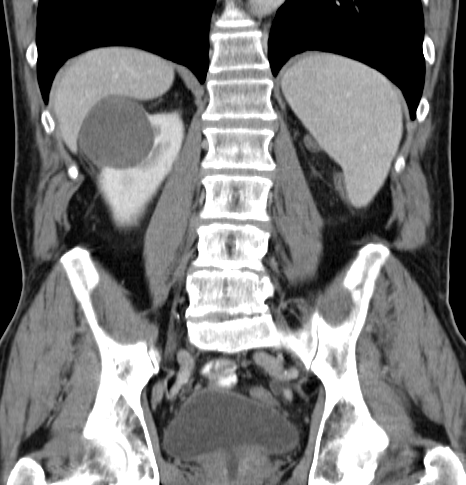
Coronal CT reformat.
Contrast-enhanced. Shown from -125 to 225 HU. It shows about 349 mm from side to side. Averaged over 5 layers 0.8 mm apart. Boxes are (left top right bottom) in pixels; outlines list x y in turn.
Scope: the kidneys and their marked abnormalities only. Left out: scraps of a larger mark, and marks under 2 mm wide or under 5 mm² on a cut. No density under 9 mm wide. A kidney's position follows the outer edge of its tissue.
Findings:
Right kidney tissue: outline (149 114 177 114 179 116 183 125 183 138 181 147 170 171 164 178 155 193 148 200 143 210 130 222 121 223 115 218 114 213 100 188 100 175 103 167 110 166 113 168 131 168 142 161 147 156 152 149 153 139 155 135 155 132 148 121). No left kidney on this image.
- The right kidney has a focal abnormality of 59 mm, lateral upper pole, outline (109 95 131 96 138 99 139 103 148 113 148 120 155 131 152 150 143 161 132 168 112 168 109 166 100 167 92 164 78 144 78 135 81 125 88 112 99 100); attenuation near 35 HU, lower than the kidney tissue beside it (about 135 HU).